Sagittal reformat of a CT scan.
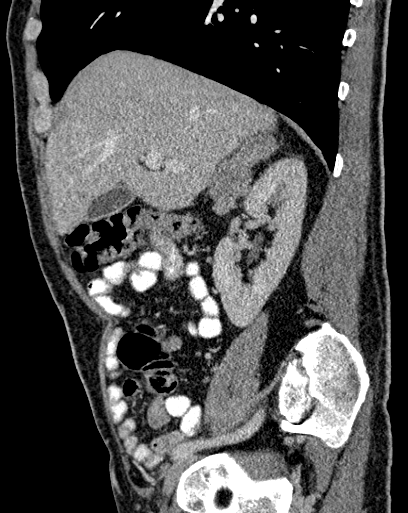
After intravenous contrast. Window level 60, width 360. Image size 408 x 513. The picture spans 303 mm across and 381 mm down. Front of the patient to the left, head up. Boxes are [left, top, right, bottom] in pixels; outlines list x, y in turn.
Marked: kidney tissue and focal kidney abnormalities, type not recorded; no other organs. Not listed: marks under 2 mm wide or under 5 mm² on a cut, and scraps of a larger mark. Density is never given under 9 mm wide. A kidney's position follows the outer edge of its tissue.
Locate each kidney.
Right kidney tissue: outline [286, 158, 295, 158, 301, 160, 304, 163, 304, 168, 307, 174, 307, 191, 305, 196, 305, 206, 301, 225, 301, 234, 293, 256, 278, 285, 268, 296, 253, 319, 245, 326, 236, 326, 230, 321, 217, 282, 214, 279, 214, 259, 220, 242, 232, 231, 232, 236, 236, 248, 236, 267, 243, 275, 244, 282, 247, 285, 249, 285, 251, 283, 252, 268, 263, 263, 267, 252, 272, 248, 272, 244, 279, 234, 279, 214, 276, 208, 281, 196, 279, 194, 276, 200, 267, 206, 264, 215, 259, 217, 253, 217, 249, 215, 245, 208, 244, 201, 252, 193, 257, 181, 261, 178, 267, 169, 274, 163].
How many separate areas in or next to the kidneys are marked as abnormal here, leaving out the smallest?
None.
No focal abnormality is marked in the right kidney on this image.